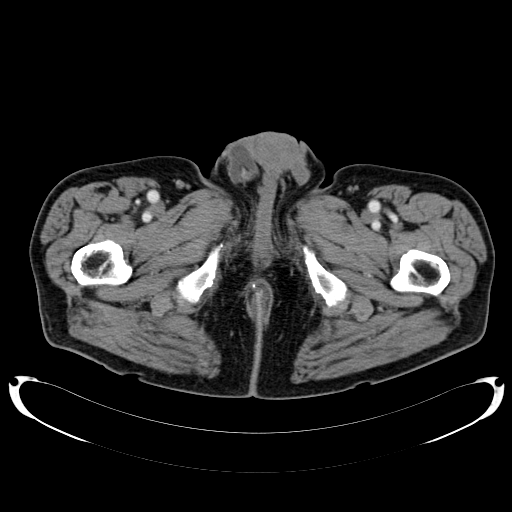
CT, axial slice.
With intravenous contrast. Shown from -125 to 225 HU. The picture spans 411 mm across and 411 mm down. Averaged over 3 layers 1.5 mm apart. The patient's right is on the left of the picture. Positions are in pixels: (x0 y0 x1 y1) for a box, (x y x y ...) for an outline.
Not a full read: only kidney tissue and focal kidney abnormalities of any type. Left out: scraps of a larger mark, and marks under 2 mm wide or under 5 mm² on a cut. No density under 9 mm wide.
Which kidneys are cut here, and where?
This slice is about 22 cm below the level of the kidneys and shows no kidney.
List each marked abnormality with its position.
None.